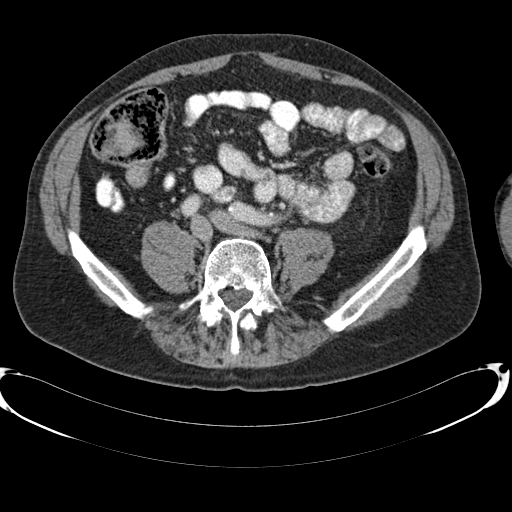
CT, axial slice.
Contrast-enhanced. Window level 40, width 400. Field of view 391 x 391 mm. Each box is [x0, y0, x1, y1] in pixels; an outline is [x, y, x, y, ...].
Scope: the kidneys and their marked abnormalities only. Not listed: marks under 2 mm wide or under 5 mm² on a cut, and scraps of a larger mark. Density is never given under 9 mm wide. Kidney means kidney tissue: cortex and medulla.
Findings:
No kidney is on this slice, which lies less than 3 cm below the level of the kidneys.